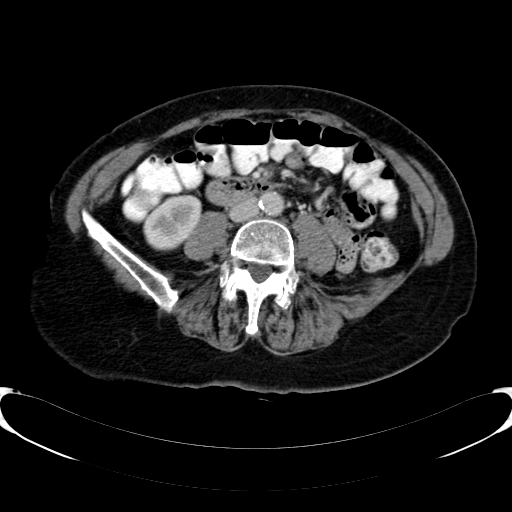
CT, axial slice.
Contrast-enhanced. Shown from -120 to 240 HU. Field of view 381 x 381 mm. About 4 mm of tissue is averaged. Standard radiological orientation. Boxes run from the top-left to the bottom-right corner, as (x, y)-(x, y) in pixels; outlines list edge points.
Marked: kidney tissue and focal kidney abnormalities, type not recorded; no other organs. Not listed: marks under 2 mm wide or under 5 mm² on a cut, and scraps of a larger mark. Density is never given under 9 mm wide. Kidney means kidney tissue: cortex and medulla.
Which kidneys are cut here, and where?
Right kidney tissue: (143, 194)-(202, 252), at the level of its lower pole. No left kidney on this image.
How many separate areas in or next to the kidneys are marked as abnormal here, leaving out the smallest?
None.
The right kidney shows no marked abnormality here.